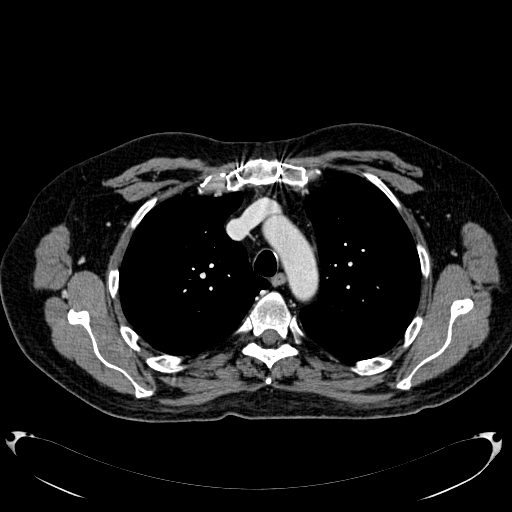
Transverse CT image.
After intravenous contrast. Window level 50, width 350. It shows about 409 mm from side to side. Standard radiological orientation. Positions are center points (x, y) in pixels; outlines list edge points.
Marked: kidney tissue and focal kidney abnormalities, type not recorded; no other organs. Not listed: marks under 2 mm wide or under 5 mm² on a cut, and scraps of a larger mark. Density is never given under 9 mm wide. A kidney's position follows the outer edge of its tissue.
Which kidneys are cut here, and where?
The slice lies above the level of the kidneys, by about 18 cm; no kidney tissue is cut.
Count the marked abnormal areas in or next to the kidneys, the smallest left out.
None.